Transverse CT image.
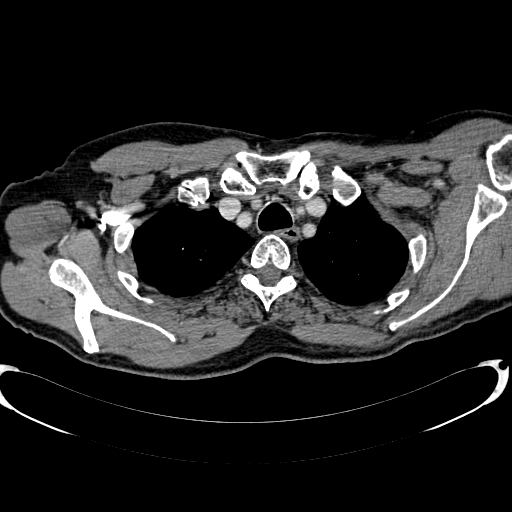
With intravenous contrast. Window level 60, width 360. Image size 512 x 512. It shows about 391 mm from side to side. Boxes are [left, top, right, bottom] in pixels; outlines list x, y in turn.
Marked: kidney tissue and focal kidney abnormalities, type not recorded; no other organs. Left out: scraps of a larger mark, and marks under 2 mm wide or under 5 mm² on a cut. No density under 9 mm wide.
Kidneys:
No kidney is on this slice, which lies about 26 cm above the level of the kidneys.